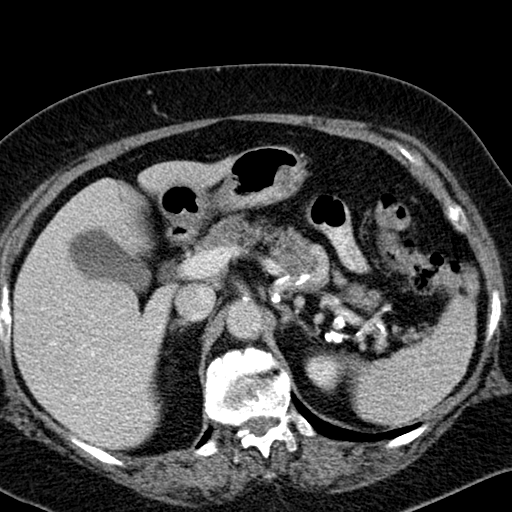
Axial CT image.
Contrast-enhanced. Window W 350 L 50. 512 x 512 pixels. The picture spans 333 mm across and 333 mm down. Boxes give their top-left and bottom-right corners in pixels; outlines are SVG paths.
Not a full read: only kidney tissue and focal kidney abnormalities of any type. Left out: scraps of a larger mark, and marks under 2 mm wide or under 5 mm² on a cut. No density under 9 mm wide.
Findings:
The right kidney ends at about this level. Left kidney tissue: outline M317 355H326L327 357L334 358L341 366L340 381L332 388L331 391H326L322 387L315 384L309 377L308 373L306 372V361L308 360V358L316 357Z, at the level of its upper third.
No lesion is recorded in the left kidney on this cut.